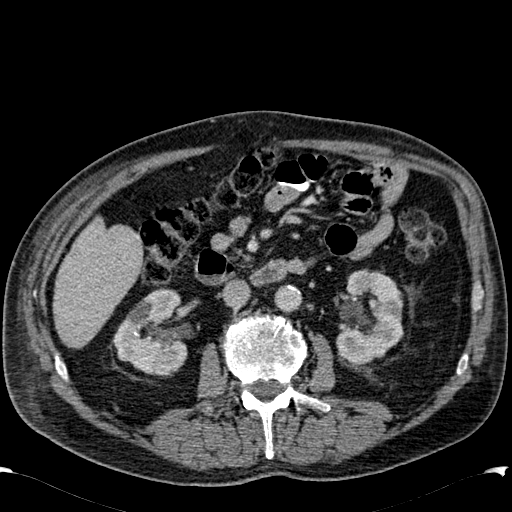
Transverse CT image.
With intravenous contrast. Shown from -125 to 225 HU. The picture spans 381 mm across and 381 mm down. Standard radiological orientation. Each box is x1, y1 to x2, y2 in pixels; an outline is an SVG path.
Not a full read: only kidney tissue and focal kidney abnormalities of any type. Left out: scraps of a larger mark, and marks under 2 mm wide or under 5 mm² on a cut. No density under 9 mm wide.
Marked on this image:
Right kidney tissue: outline M162 290H171L176 292L179 295L181 303L174 310L171 317L163 318H162L164 319L157 324L153 330V338L161 345L168 344L173 341H180L184 343L187 347V356L183 366L170 376L146 374L139 371L131 363L120 360L118 358V353L114 340L119 327L129 317L130 320L135 323H143L146 321L150 314L151 307L150 302L144 300L151 293Z; the slice crosses its mid portion. Left kidney tissue: outline M358 271L377 272L385 275L394 281L399 291L398 295L403 302L404 310L402 315L403 322L406 328L405 337L396 345L391 347L382 358L365 364L352 362L346 358L337 349L336 345L340 334L343 333L346 329L354 328L362 333H364L369 330L378 320L375 317V310L380 305L382 301L379 297L372 293L348 294L347 292L350 277Z.
[{"finding": "abnormality", "kidney": "right", "site": "anterior part", "size": "20 x 14 mm", "density": "mean about 25 HU, lower than the kidney tissue beside it (about 100 HU)", "location": "x1=127 y1=300 x2=152 y2=324"},
{"finding": "abnormality", "kidney": "left", "site": "anterolateral part", "size": "6 x 4 mm", "location": "x1=397 y1=291 x2=404 y2=300"}]